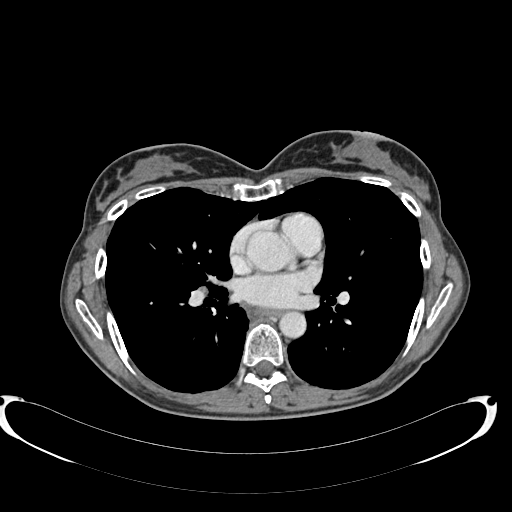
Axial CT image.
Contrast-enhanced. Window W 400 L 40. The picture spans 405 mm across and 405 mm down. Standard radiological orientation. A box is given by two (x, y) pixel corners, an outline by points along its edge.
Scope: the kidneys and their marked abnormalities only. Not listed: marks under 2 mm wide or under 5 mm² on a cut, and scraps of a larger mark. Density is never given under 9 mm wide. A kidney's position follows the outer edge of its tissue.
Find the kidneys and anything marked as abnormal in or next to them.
The slice lies above the level of the kidney, by roughly 13 cm; no kidney tissue is cut.